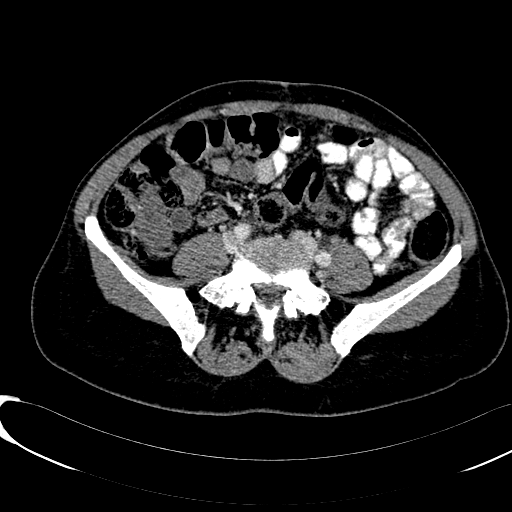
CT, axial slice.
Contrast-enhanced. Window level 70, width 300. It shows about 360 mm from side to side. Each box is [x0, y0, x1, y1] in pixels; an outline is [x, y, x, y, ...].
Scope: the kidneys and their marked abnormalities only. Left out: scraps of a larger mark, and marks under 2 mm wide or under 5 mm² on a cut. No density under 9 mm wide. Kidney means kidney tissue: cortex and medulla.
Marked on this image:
This slice is about 4 cm below the level of the kidneys and shows no kidney.